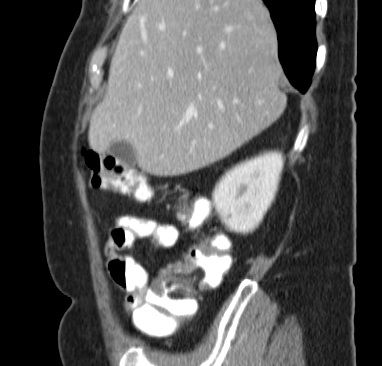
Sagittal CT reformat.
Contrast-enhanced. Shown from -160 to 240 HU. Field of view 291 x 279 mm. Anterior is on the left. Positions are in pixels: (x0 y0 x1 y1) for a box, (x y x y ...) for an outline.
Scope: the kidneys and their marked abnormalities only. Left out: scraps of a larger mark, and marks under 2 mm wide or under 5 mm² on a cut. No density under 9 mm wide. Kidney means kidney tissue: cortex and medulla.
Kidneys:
Right kidney tissue: outline (273 151 281 153 283 158 283 166 271 205 264 214 260 223 253 230 230 230 222 222 214 203 214 191 218 182 228 171 236 167 240 163 244 163 249 159).